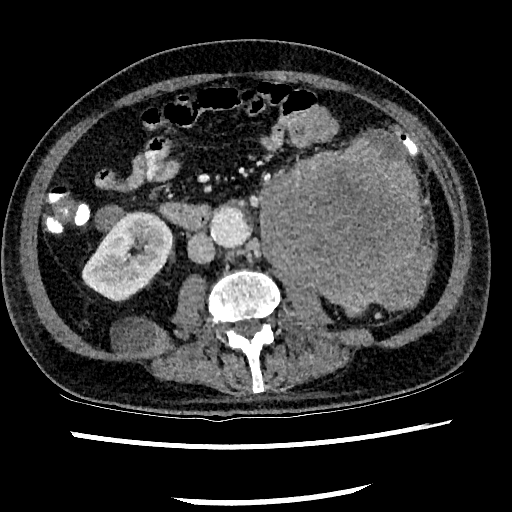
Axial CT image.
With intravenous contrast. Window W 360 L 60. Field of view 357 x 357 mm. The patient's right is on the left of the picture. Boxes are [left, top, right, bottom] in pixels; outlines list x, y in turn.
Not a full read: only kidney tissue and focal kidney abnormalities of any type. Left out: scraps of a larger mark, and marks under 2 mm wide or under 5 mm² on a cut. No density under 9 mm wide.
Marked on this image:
Right kidney tissue: outline [137, 212, 141, 212, 143, 214, 149, 214, 153, 217, 156, 217, 166, 225, 173, 237, 172, 249, 169, 253, 169, 257, 165, 264, 150, 284, 126, 300, 110, 300, 90, 287, 86, 283, 83, 277, 83, 272, 92, 256, 113, 227, 128, 214, 134, 214], cut through its lower third. Left kidney tissue: [418, 222, 433, 249].
[{"finding": "lesion", "kidney": "right", "site": "anterolateral part", "size": "23 x 18 mm", "density": "attenuation near 50 HU, darker than the nearby kidney tissue (about 165 HU)", "location": "[94, 204, 128, 234]"},
{"finding": "lesion", "kidney": "left", "size": "132 x 125 mm", "density": "average density 55 HU", "location": "outline [372, 129, 386, 130, 392, 133, 391, 134, 396, 137, 406, 149, 409, 159, 415, 168, 422, 194, 422, 206, 426, 215, 424, 229, 420, 235, 420, 241, 423, 245, 427, 247, 432, 246, 434, 251, 434, 261, 421, 294, 413, 305, 401, 310, 388, 310, 378, 304, 372, 304, 365, 307, 358, 317, 352, 317, 346, 314, 346, 308, 342, 305, 336, 302, 329, 301, 328, 299, 324, 299, 324, 297, 311, 292, 303, 290, 288, 281, 282, 275, 265, 252, 262, 244, 261, 208, 264, 195, 269, 184, 279, 175, 287, 172, 313, 155, 320, 154, 326, 151, 343, 151, 354, 145, 361, 136, 367, 133, 368, 131, 371, 131]"}]